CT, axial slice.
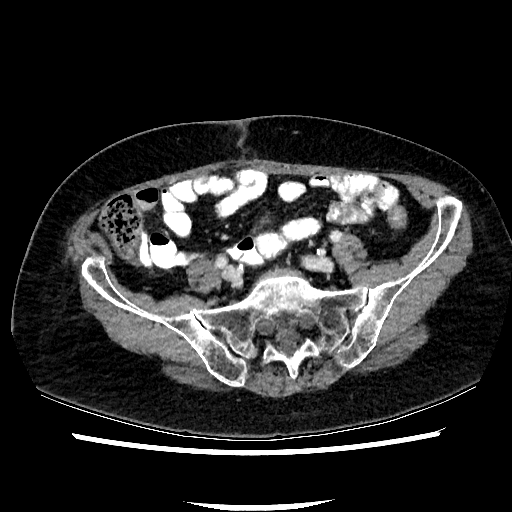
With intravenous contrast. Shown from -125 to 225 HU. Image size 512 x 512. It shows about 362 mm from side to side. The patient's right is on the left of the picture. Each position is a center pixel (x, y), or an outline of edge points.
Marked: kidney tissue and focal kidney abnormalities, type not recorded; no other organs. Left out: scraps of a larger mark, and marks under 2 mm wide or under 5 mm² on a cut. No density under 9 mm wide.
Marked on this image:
This slice is roughly 6 cm below the level of the kidneys and shows no kidney.